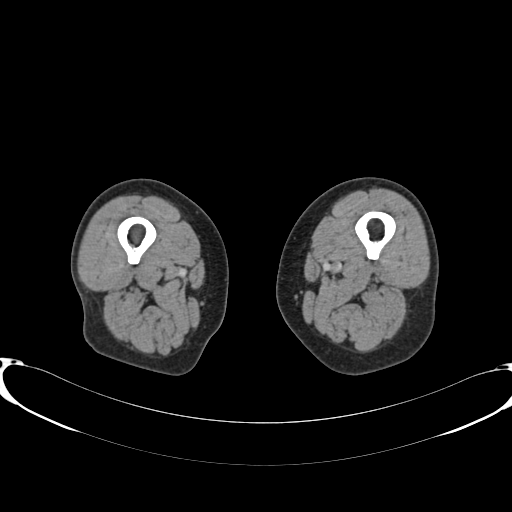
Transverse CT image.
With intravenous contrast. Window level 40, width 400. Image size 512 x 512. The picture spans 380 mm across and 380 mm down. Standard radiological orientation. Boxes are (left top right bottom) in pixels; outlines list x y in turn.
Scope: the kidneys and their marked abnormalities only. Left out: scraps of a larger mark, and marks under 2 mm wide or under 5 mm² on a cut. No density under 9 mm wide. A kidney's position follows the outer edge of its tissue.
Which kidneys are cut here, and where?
This slice is roughly 39 cm below the level of the kidneys and shows no kidney.
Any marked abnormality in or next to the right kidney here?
No.
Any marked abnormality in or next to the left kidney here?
No.